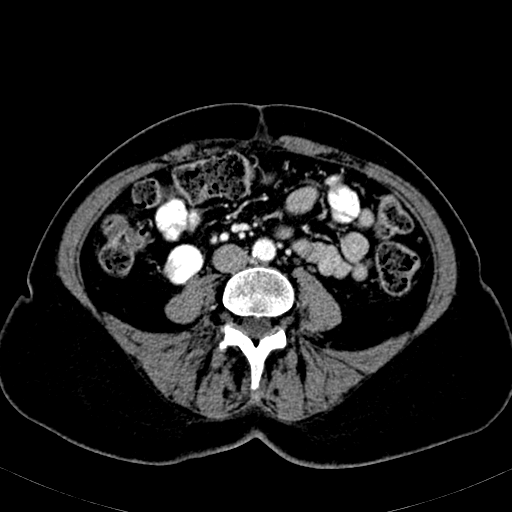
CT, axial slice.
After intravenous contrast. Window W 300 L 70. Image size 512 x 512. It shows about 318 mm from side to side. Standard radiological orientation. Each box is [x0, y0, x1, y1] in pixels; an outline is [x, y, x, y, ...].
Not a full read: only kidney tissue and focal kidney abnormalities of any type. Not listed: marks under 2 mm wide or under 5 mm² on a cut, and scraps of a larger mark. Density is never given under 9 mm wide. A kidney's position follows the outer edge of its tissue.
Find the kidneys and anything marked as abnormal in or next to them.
This slice is roughly 3 cm below the level of the kidneys and shows no kidney.